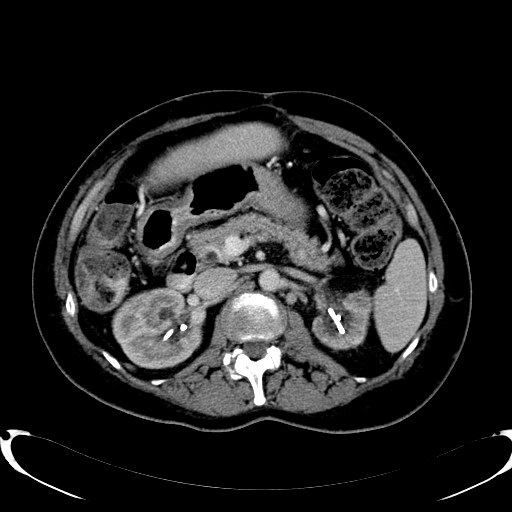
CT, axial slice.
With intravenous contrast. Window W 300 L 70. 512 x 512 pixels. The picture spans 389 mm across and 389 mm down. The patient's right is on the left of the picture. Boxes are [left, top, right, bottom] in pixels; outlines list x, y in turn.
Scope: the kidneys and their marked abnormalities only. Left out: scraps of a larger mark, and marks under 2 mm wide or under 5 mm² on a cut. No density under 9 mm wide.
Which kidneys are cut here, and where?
Right kidney tissue: outline [160, 288, 173, 288, 176, 291, 180, 292, 185, 300, 185, 307, 172, 307, 169, 310, 164, 311, 160, 315, 158, 319, 168, 320, 168, 323, 165, 324, 169, 327, 165, 329, 166, 331, 152, 331, 151, 336, 154, 340, 159, 345, 166, 345, 175, 339, 185, 336, 192, 330, 199, 328, 201, 331, 201, 342, 191, 356, 178, 365, 165, 369, 146, 369, 130, 359, 124, 348, 118, 342, 116, 334, 114, 337, 113, 321, 118, 310, 132, 297, 140, 295, 144, 292]; the slice crosses its middle third. Left kidney tissue: outline [354, 292, 364, 292, 369, 297, 369, 325, 364, 338, 360, 344, 354, 348, 336, 350, 324, 343, 314, 333, 312, 333, 312, 322, 314, 318, 316, 319, 320, 315, 324, 315, 324, 327, 329, 334, 338, 337, 346, 335, 351, 330, 350, 321, 352, 319, 352, 316, 349, 312, 344, 311, 343, 301].
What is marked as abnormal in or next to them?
No abnormality is recorded in either kidney on this cut.